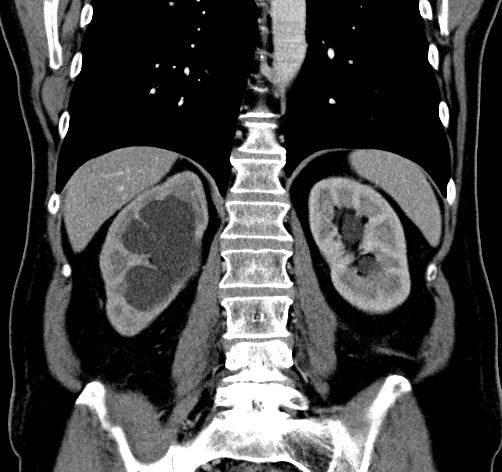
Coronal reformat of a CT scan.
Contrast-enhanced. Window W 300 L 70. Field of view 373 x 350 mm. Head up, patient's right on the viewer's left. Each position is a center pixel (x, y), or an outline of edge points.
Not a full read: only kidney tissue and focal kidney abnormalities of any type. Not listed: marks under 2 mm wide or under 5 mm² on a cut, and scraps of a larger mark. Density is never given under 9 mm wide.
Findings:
Right kidney tissue: outline (183, 171) (194, 173) (200, 180) (205, 193) (205, 198) (208, 207) (208, 223) (202, 235) (197, 237) (195, 211) (189, 204) (171, 196) (164, 198) (142, 211) (139, 219) (133, 224) (120, 242) (129, 253) (136, 255) (140, 261) (139, 265) (135, 266) (129, 272) (126, 278) (126, 287) (123, 291) (129, 302) (134, 306) (147, 306) (153, 302) (160, 301) (166, 297) (170, 297) (171, 303) (154, 320) (137, 334) (123, 334) (111, 323) (107, 313) (107, 291) (105, 287) (105, 282) (100, 272) (99, 265) (101, 249) (113, 222) (122, 209) (145, 191) (167, 180) (174, 174). Left kidney tissue: outline (332, 177) (348, 178) (374, 189) (386, 200) (400, 219) (402, 227) (404, 229) (406, 241) (406, 253) (408, 256) (408, 266) (410, 274) (410, 292) (406, 300) (400, 306) (393, 310) (384, 313) (371, 313) (363, 311) (353, 306) (344, 299) (335, 288) (331, 278) (330, 266) (325, 260) (315, 242) (309, 223) (309, 197) (313, 186) (321, 180).
No abnormality is recorded in the left kidney on this cut.